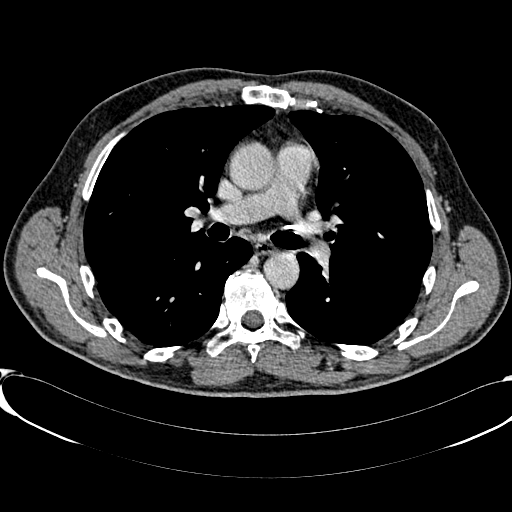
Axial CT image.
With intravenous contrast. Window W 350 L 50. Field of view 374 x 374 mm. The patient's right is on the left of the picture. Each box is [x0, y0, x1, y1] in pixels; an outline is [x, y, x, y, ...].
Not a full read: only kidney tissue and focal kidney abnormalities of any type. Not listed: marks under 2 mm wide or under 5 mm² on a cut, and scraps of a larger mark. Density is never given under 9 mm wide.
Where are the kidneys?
This slice is about 14 cm above the level of the kidneys and shows no kidney.
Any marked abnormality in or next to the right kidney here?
No.
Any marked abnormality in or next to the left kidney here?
No.